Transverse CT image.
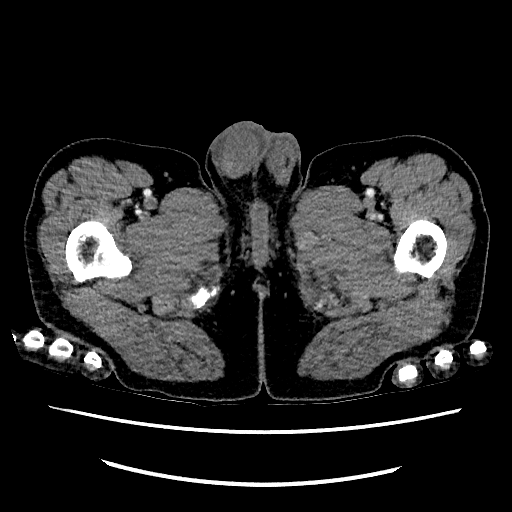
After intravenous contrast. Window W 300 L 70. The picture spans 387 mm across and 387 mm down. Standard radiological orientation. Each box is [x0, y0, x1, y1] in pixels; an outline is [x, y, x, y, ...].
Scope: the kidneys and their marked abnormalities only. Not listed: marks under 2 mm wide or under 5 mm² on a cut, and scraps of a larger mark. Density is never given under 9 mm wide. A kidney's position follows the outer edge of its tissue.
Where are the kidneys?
No kidney is on this slice, which lies roughly 26 cm below the level of the kidney.
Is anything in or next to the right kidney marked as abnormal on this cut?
No.
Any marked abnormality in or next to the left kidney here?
No.